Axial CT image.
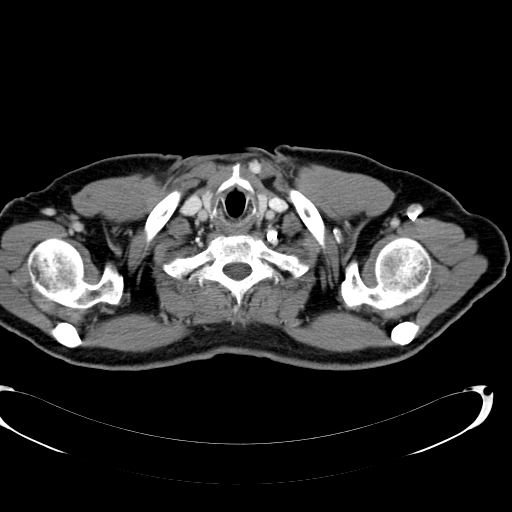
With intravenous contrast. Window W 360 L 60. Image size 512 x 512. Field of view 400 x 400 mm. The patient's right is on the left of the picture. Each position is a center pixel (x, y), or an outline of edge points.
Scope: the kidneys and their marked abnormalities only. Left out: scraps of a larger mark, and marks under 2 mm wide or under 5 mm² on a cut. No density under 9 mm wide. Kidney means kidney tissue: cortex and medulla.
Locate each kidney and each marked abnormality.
No kidney is on this slice, which lies about 30 cm above the level of the kidney.